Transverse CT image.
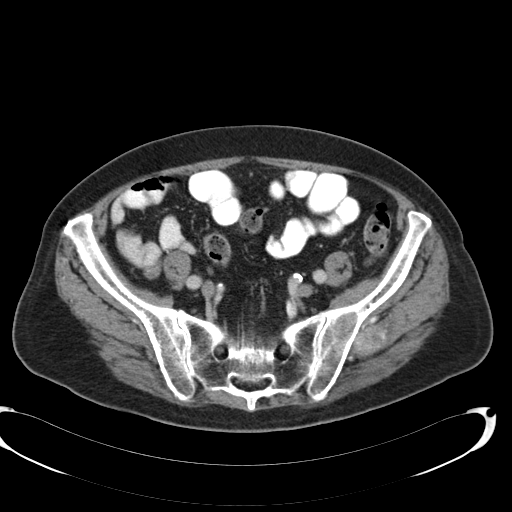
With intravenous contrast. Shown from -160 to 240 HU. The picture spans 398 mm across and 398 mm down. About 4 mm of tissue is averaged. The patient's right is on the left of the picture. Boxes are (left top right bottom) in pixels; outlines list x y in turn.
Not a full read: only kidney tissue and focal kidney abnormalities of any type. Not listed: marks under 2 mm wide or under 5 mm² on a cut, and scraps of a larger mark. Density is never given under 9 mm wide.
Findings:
This slice is roughly 10 cm below the level of the kidneys and shows no kidney.